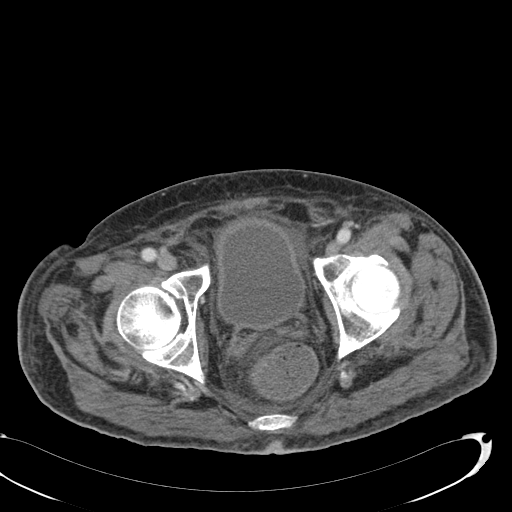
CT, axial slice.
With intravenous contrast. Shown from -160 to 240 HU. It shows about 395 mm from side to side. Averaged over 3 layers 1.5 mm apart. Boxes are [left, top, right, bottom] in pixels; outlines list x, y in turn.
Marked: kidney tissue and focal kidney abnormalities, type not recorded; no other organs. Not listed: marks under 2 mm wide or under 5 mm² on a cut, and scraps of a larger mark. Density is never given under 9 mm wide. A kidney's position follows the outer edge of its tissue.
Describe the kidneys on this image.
No kidney is on this slice, which lies about 12 cm below the level of the kidneys.